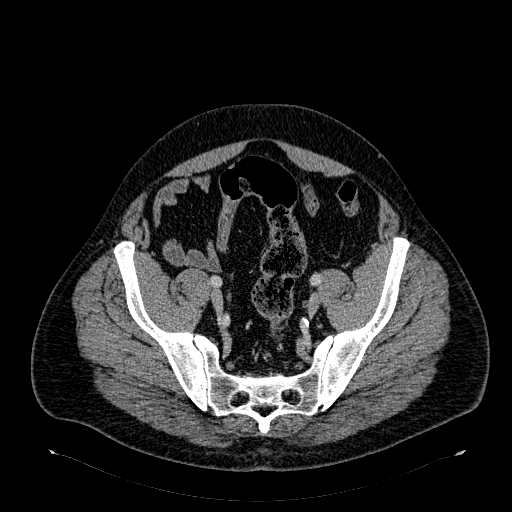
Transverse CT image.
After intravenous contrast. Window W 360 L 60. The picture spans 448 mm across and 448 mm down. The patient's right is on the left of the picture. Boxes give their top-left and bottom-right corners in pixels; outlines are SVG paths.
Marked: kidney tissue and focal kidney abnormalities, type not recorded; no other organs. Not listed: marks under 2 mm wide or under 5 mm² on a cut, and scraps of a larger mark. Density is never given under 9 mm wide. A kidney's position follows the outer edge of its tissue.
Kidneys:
No kidney is on this slice, which lies roughly 13 cm below the level of the kidneys.